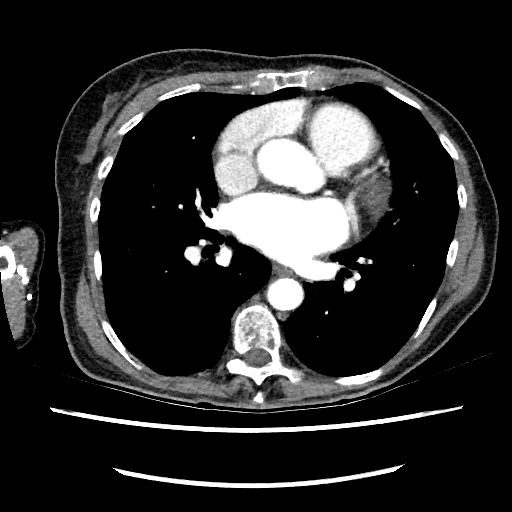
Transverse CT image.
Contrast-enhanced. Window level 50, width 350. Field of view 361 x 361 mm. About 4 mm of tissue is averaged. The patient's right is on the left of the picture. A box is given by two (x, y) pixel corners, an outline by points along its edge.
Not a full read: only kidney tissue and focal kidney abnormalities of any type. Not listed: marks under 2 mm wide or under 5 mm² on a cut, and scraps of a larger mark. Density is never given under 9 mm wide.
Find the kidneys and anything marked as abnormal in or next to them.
This slice is about 8 cm above the level of the kidneys and shows no kidney.